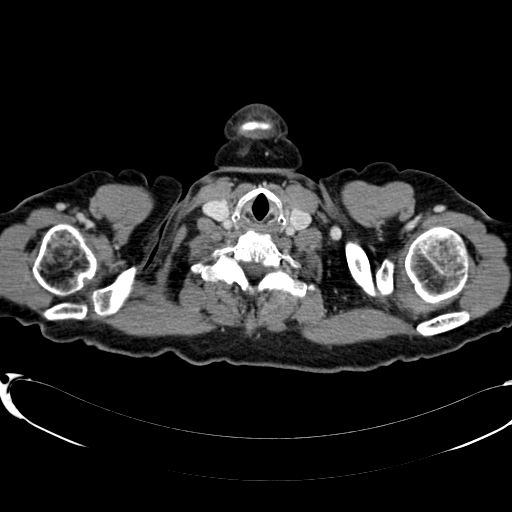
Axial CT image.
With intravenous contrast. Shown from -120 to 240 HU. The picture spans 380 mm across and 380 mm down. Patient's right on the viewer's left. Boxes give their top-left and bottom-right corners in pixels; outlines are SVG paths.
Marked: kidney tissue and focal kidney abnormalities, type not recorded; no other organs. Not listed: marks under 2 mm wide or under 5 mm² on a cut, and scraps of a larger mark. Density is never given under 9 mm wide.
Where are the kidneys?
This slice is about 31 cm above the level of the kidneys and shows no kidney.
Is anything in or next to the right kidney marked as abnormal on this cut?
No.
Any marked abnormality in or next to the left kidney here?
No.